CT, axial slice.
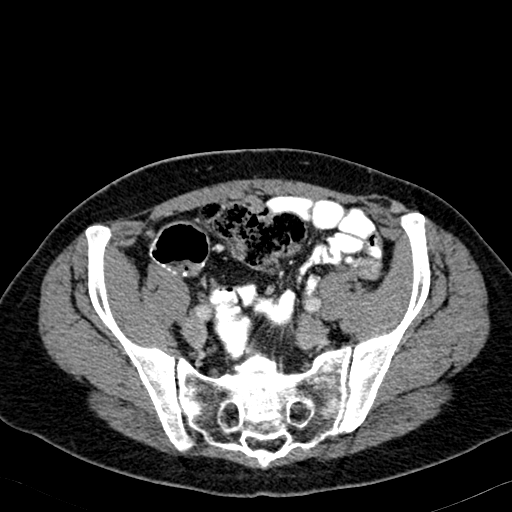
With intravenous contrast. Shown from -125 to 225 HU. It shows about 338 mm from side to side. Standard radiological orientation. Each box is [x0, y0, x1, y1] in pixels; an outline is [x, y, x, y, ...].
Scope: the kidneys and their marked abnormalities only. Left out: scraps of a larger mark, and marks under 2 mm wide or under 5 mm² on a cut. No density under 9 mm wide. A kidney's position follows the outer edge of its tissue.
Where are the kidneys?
The slice lies below the level of the kidneys, by about 8 cm; no kidney tissue is cut.
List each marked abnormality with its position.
None.